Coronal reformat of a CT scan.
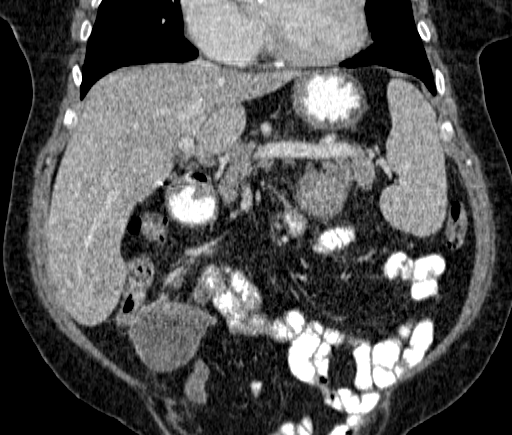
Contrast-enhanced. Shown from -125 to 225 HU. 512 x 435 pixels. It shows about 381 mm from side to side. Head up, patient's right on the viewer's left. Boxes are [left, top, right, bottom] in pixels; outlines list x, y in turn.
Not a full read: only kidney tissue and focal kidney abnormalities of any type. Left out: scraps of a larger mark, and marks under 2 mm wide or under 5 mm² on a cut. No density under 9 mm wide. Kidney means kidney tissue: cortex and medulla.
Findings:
No right kidney on this image. No left kidney tissue is outlined on this cut, only the mass.
36 x 32 mm mass next to the left kidney, at [298, 172, 348, 219]; more likely arising from the adrenal gland than from the kidney; mean about 70 HU.